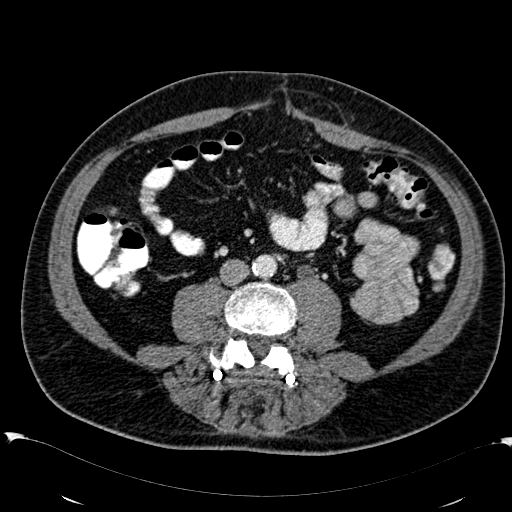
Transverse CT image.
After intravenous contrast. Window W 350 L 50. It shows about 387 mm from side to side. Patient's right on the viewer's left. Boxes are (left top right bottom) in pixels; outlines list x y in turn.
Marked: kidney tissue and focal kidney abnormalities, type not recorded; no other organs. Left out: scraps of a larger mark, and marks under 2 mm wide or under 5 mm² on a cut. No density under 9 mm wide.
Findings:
This slice is less than 3 cm below the level of the kidneys and shows no kidney.